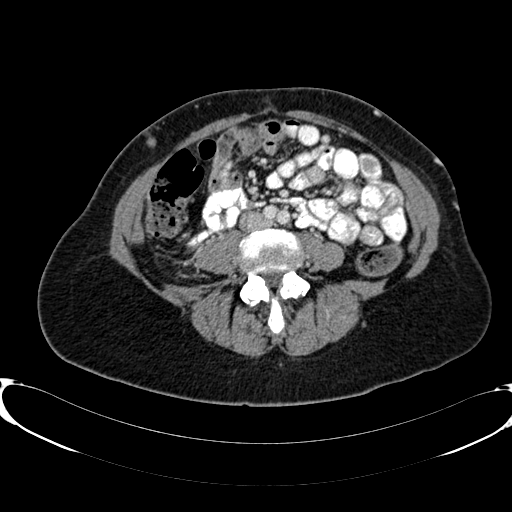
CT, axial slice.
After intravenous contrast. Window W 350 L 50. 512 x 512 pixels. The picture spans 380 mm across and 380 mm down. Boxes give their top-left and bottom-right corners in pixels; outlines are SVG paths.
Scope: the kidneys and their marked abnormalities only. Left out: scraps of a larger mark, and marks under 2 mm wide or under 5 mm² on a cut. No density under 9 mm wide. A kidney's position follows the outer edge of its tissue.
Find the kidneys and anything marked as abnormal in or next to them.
This slice is less than 3 cm below the level of the kidneys and shows no kidney.